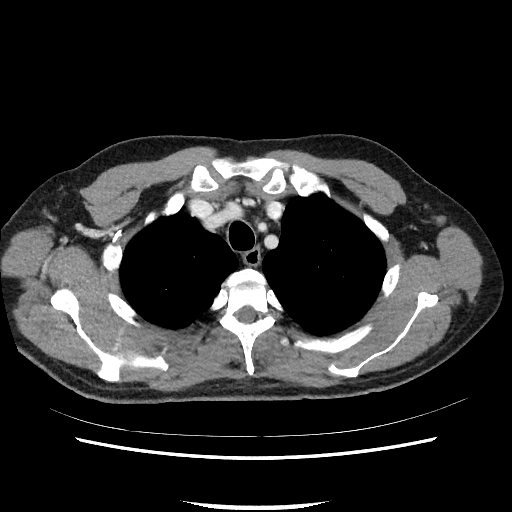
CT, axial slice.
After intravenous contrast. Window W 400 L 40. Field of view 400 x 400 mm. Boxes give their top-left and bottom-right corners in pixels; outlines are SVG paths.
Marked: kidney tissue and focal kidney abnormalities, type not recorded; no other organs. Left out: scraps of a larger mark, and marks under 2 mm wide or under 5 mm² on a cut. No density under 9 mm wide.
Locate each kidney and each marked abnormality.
The slice lies above the level of the kidneys, by roughly 23 cm; no kidney tissue is cut.